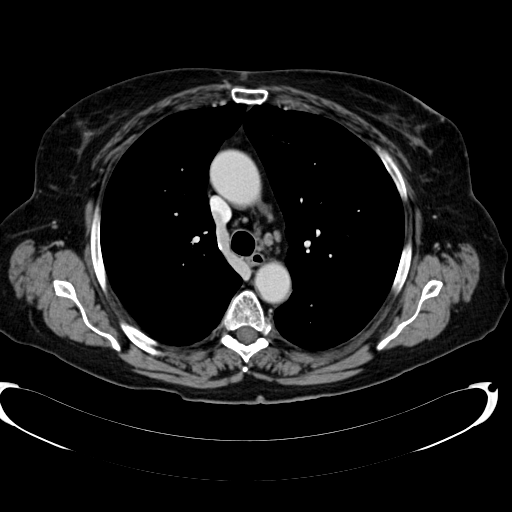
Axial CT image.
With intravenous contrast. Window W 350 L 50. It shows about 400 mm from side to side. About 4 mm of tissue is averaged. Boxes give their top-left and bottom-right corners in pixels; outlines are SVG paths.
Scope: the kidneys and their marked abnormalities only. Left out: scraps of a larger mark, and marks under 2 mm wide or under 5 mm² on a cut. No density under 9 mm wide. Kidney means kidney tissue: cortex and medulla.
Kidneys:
This slice is about 20 cm above the level of the kidneys and shows no kidney.